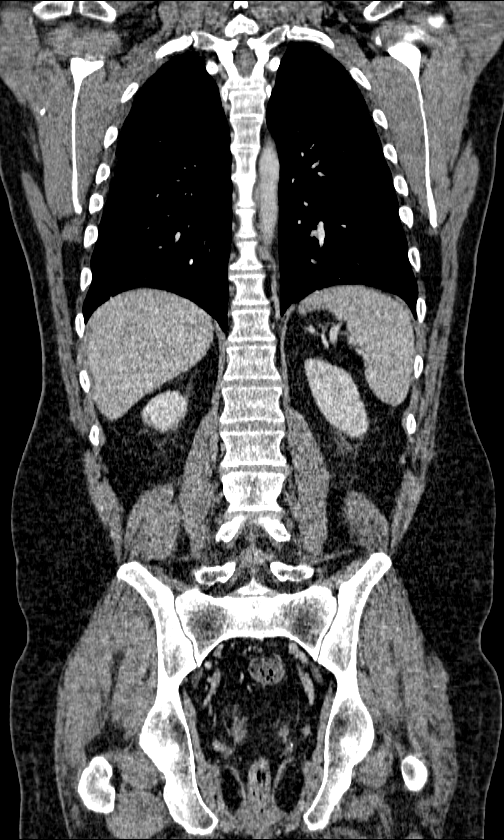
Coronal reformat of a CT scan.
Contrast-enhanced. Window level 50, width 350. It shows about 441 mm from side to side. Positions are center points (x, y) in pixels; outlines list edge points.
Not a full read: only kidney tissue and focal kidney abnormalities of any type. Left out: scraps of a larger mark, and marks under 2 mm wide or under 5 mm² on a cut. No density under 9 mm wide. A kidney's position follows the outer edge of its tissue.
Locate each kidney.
Right kidney tissue: outline (163, 393) (176, 393) (183, 400) (184, 403) (183, 416) (175, 427) (172, 429) (160, 429) (152, 423) (149, 423) (144, 418) (145, 407) (155, 396) (159, 396). Left kidney tissue: outline (308, 358) (319, 358) (325, 362) (328, 362) (330, 365) (337, 365) (349, 375) (354, 383) (358, 395) (360, 396) (362, 407) (365, 408) (365, 432) (361, 435) (348, 434) (330, 420) (328, 420) (322, 413) (311, 391) (310, 383) (305, 370) (305, 362).
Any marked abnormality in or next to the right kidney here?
No. No focal abnormality is marked in the right kidney on this image.
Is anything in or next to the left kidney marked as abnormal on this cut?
No. No focal abnormality is marked in the left kidney on this image.